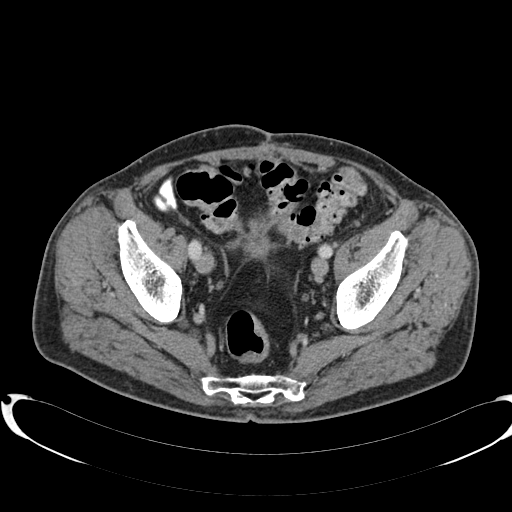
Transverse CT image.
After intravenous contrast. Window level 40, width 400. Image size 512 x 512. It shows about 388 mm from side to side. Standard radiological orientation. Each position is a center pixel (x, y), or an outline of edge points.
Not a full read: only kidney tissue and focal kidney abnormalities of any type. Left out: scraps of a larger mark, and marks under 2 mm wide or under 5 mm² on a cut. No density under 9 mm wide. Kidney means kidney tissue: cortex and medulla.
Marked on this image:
No kidney is on this slice, which lies roughly 11 cm below the level of the kidneys.